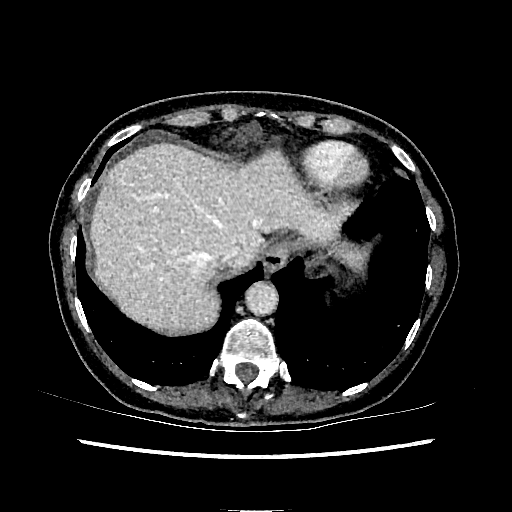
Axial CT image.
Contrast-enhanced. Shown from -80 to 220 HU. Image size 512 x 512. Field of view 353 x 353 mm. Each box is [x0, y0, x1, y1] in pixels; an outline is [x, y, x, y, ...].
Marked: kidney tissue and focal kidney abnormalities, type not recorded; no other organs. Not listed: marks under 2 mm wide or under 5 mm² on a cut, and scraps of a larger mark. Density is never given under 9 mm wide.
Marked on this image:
The slice lies above the level of the kidneys, by about 4 cm; no kidney tissue is cut.